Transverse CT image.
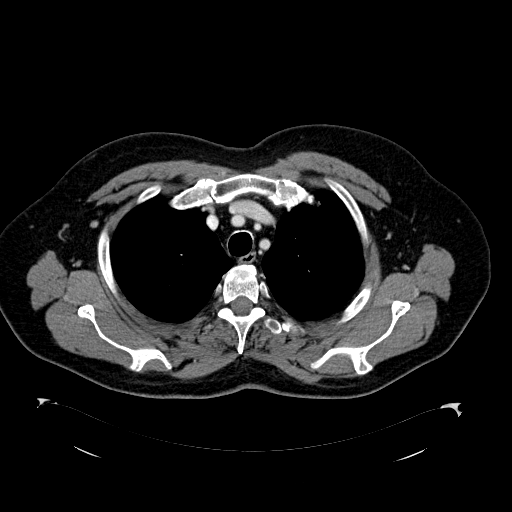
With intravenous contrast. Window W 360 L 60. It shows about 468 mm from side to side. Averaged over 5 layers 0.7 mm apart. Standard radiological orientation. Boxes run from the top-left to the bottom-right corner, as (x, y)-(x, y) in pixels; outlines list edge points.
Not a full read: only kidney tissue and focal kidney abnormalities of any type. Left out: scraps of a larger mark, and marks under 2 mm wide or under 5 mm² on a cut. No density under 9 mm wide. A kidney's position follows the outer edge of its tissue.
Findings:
The slice lies above the level of the kidneys, by roughly 22 cm; no kidney tissue is cut.